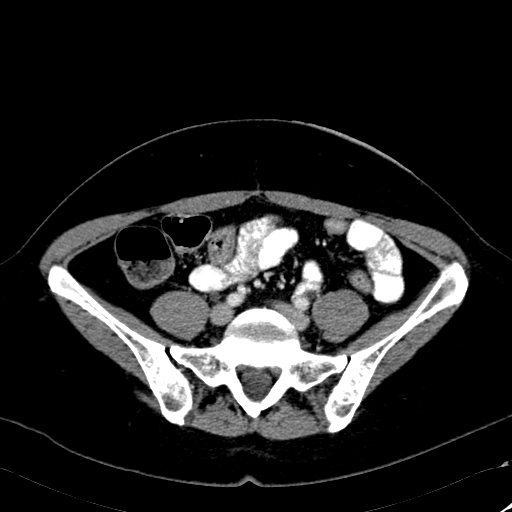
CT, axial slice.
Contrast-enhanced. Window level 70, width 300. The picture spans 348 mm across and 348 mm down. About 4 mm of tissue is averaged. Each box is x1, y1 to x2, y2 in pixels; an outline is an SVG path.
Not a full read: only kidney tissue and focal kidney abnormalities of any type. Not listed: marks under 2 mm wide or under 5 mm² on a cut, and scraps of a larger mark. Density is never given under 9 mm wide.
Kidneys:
This slice is less than 3 cm below the level of the kidneys and shows no kidney.